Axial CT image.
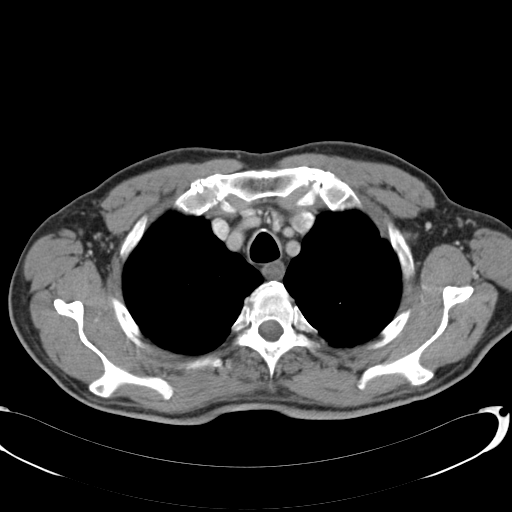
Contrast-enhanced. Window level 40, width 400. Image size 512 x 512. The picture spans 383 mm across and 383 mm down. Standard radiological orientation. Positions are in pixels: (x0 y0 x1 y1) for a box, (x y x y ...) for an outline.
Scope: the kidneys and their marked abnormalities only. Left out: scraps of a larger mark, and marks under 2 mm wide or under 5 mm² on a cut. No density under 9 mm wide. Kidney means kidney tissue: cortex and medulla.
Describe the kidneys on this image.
The slice lies above the level of the kidneys, by about 27 cm; no kidney tissue is cut.